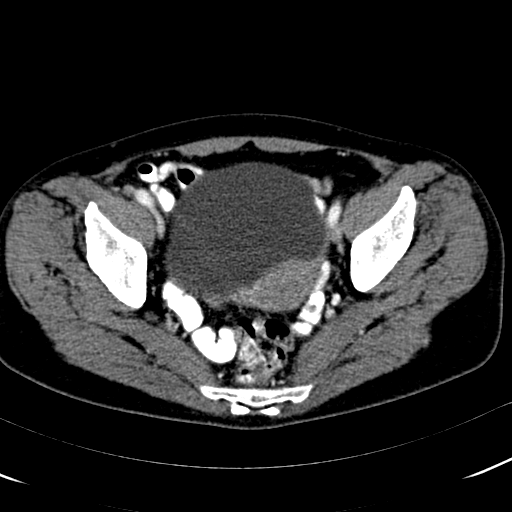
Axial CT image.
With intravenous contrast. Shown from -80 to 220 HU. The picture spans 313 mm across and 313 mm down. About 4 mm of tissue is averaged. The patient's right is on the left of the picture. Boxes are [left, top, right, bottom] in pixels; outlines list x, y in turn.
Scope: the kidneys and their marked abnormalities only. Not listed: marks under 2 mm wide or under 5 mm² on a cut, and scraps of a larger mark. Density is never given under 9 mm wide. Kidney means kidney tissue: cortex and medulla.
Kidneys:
No kidney is on this slice, which lies about 13 cm below the level of the kidneys.